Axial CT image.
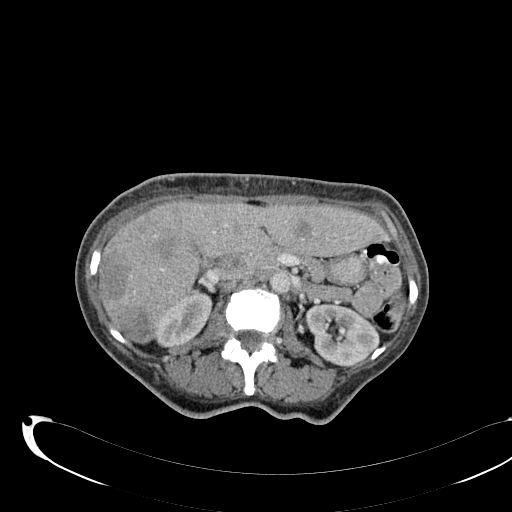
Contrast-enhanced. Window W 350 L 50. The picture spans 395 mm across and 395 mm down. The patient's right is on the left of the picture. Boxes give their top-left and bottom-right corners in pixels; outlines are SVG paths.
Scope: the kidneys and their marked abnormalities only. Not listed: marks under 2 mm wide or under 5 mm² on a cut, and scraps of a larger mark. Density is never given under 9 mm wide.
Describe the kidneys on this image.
Right kidney tissue: outline M198 295H206L209 297L211 301V310L208 314L203 328L194 336L174 347H165L160 344L157 338L159 325L162 318L168 311L175 306L184 302L187 299H190Z, at the level of its upper pole. Left kidney tissue: outline M323 305L348 307L360 313L377 330L380 336V344L363 362L356 365L333 364L325 360L322 355L317 351L315 347V337L307 322V312L314 306Z.
No focal abnormality is recorded in either kidney on this cut.